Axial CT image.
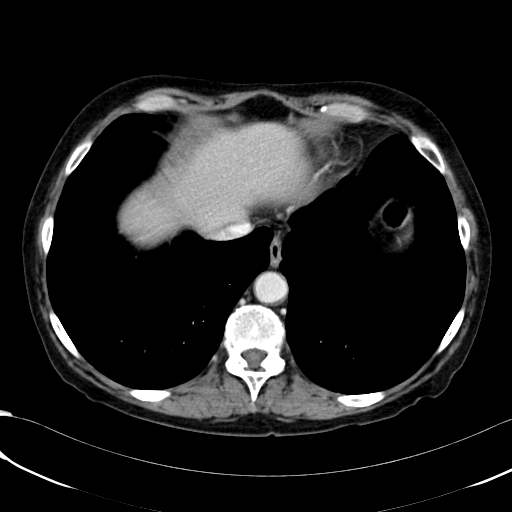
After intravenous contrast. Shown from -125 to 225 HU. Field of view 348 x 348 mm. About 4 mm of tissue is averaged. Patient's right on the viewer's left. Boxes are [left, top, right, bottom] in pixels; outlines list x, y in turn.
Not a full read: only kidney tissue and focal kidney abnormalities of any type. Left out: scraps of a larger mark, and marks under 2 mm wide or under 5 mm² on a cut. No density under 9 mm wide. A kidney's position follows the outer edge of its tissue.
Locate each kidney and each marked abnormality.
The slice lies above the level of the kidneys, by roughly 5 cm; no kidney tissue is cut.